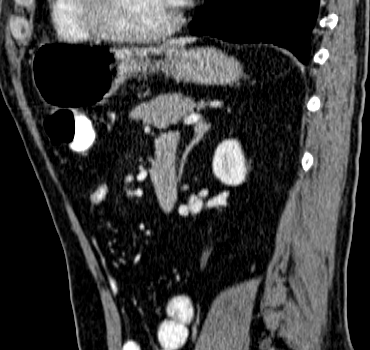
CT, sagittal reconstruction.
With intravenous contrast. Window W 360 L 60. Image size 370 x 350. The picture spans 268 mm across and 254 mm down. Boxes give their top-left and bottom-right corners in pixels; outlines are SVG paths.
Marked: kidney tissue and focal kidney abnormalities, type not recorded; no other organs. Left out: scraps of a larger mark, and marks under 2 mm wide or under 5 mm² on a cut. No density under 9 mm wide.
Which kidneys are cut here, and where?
Left kidney tissue: outline M228 139H234L238 141L244 154L246 164L248 166V175L246 180L239 186H224L221 182L217 180L212 170V161L215 156L217 147L223 141H226Z.
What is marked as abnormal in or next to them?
The left kidney shows no marked abnormality here.